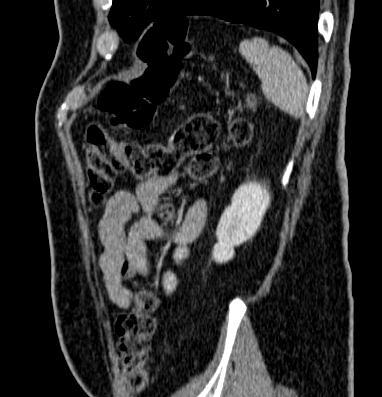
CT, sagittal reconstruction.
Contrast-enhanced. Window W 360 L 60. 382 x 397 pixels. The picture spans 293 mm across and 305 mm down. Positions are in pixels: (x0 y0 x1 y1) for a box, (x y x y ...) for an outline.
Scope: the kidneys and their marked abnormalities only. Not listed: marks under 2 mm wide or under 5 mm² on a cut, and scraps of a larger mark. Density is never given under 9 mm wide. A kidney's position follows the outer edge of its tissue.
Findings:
Left kidney tissue: outline (247 182 257 182 268 190 270 196 268 209 264 214 260 227 251 240 248 240 238 246 234 251 233 258 228 260 224 264 219 264 213 258 213 248 214 245 217 243 218 223 220 221 222 214 231 204 236 190).
No abnormality is recorded in the left kidney on this cut.